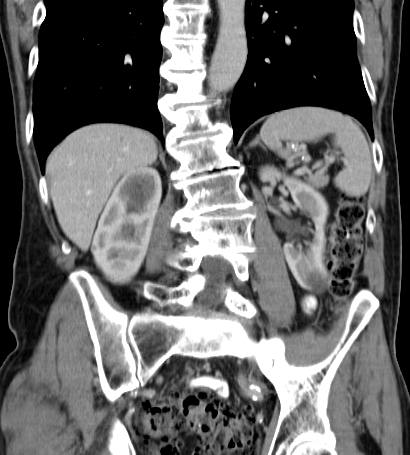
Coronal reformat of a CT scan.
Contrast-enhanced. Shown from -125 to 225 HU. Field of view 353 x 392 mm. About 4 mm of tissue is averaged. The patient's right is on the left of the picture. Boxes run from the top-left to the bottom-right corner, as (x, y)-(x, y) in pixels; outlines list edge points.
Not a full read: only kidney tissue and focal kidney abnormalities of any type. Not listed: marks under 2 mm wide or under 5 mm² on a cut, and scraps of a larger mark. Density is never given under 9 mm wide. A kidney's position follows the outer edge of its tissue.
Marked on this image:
Right kidney tissue: outline (146, 166) (151, 169) (155, 169) (160, 176) (162, 185) (161, 201) (156, 214) (154, 226) (150, 234) (147, 253) (138, 272) (132, 280) (126, 284) (114, 284) (105, 277) (103, 272) (99, 269) (95, 262) (92, 251) (95, 249) (95, 247) (92, 246) (93, 236) (98, 227) (103, 211) (121, 178) (128, 170). Left kidney tissue: outline (266, 167) (272, 167) (280, 172) (282, 175) (298, 179) (307, 183) (316, 189) (324, 197) (328, 205) (328, 216) (326, 224) (324, 226) (326, 248) (323, 257) (323, 261) (327, 274) (326, 276) (311, 275) (308, 278) (309, 288) (307, 290) (302, 288) (294, 278) (285, 258) (284, 245) (286, 242) (291, 242) (297, 250) (304, 250) (313, 238) (315, 225) (310, 216) (294, 204) (290, 191) (287, 189) (282, 179) (275, 182) (262, 181) (261, 172) (262, 169).
[{"finding": "lesion", "kidney": "right", "notes": "smaller than 5 mm in this plane", "location": "(90, 245)-(97, 251)"},
{"finding": "lesion", "kidney": "right", "site": "upper pole", "size": "27 x 25 mm", "density": "average density 25 HU, hypodense to the adjacent parenchyma (100 HU)", "location": "(122, 175)-(155, 205)"},
{"finding": "lesion", "kidney": "left", "site": "lateral lower pole", "size": "19 x 18 mm", "density": "about 20 HU inside, hypodense to the adjacent parenchyma (85 HU)", "location": "(307, 273)-(330, 295)"}]